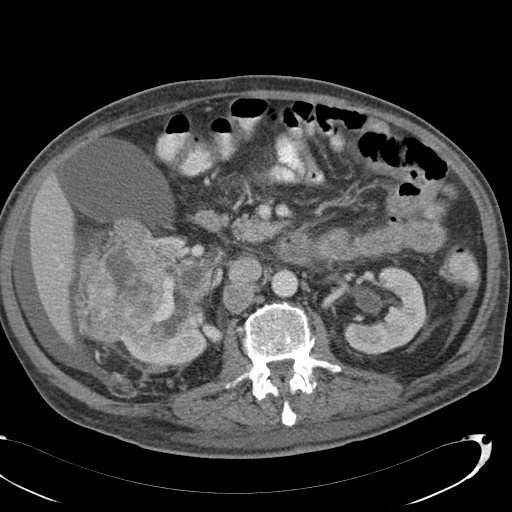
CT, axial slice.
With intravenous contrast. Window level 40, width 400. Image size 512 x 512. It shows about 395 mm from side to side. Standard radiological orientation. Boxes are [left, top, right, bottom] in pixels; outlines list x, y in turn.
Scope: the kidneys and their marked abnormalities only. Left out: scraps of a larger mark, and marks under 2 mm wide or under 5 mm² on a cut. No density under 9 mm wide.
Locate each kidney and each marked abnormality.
Right kidney tissue: in two parts, outline [180, 323, 186, 325, 192, 324, 193, 327, 201, 333, 201, 335, 205, 338, 206, 341, 205, 350, 187, 364, 168, 367, 175, 369, 149, 370, 167, 370, 161, 372, 144, 372, 143, 369, 139, 368, 147, 368, 147, 367, 143, 367, 151, 367, 153, 366, 143, 364, 136, 359, 128, 351, 125, 342, 148, 332, 156, 337, 161, 338, 173, 336, 178, 330] and outline [154, 236, 159, 237, 181, 237, 182, 239, 185, 240, 185, 246, 183, 250, 176, 257, 171, 259, 170, 251, 168, 248, 155, 240, 153, 238]. The left renal parenchyma is at [343, 265, 428, 356], at the level of its mid portion.
| Finding | Site and notes | Size | Density | Location |
|---|---|---|---|---|
| focal lesion, right kidney | - | 10.0 x 8.2 cm | average density 65 HU, darker than the nearby kidney tissue (about 90 HU) | outline [118, 219, 137, 219, 143, 222, 150, 231, 152, 236, 163, 245, 168, 247, 170, 250, 171, 262, 169, 267, 169, 273, 172, 275, 174, 282, 174, 313, 167, 321, 163, 321, 154, 325, 149, 332, 128, 340, 126, 342, 101, 342, 96, 340, 90, 340, 80, 335, 77, 326, 77, 297, 80, 262, 85, 254, 96, 247, 102, 245, 107, 240, 111, 228] |
The left kidney shows no marked focal lesion here.